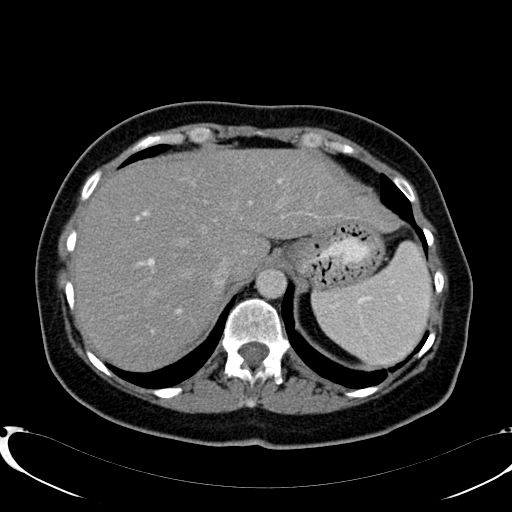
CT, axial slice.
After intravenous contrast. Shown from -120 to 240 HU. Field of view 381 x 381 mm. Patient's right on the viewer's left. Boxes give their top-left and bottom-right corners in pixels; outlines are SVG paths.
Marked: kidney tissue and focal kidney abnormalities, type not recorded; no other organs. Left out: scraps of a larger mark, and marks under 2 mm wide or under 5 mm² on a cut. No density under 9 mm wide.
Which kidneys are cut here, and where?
No kidney is on this slice, which lies less than 3 cm above the level of the kidneys.
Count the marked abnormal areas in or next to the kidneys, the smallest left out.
None.